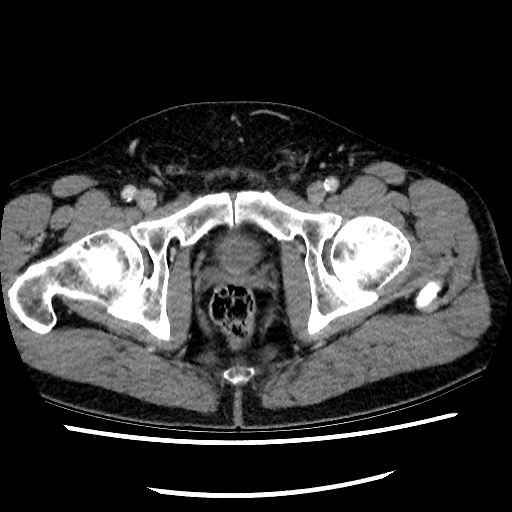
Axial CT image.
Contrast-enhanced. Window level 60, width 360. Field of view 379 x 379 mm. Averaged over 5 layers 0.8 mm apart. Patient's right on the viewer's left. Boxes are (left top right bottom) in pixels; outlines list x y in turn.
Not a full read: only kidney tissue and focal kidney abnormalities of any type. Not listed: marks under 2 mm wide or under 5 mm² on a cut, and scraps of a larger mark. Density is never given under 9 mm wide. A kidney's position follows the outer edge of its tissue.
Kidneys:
The slice lies below the level of the kidneys, by about 19 cm; no kidney tissue is cut.